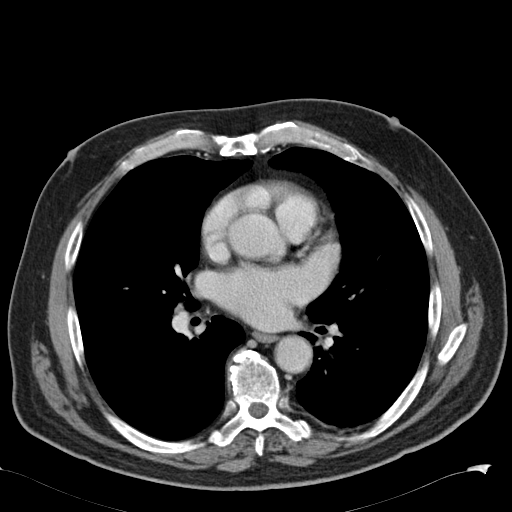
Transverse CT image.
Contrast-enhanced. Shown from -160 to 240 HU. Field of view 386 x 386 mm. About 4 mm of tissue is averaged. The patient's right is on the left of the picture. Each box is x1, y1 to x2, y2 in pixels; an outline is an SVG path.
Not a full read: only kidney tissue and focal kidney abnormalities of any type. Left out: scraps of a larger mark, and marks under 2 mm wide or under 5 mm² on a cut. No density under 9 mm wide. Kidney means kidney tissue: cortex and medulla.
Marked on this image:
This slice is roughly 16 cm above the level of the kidney and shows no kidney.